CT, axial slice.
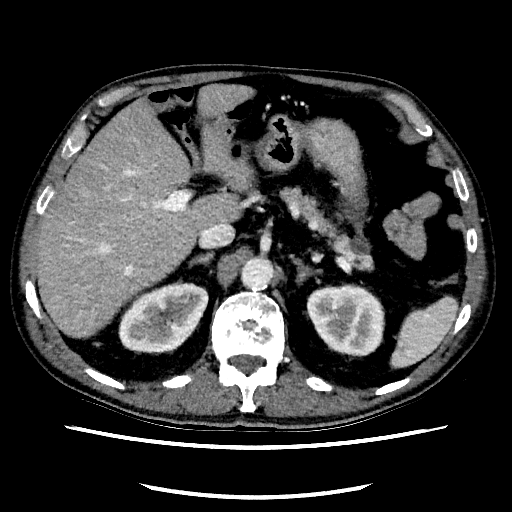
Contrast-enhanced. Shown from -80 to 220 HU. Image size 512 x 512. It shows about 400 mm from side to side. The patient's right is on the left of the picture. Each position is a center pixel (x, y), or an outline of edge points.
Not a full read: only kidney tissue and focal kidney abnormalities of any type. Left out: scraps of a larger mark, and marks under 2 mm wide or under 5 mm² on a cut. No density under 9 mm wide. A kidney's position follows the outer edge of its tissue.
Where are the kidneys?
Right kidney tissue: outline (177, 283) (188, 283) (197, 285) (198, 287) (205, 289) (208, 293) (209, 301) (193, 332) (180, 346) (170, 351) (133, 351) (132, 349) (125, 347) (122, 340) (120, 339) (119, 326) (124, 312) (128, 309) (133, 301) (140, 297) (142, 294) (149, 293) (154, 291) (155, 289) (162, 288) (165, 285), cut through its upper pole. Left kidney tissue: outline (344, 285) (355, 285) (356, 287) (365, 288) (367, 291) (374, 294) (378, 298) (381, 305) (383, 306) (383, 339) (381, 340) (379, 346) (369, 355) (366, 356) (353, 356) (348, 355) (347, 353) (334, 351) (324, 342) (324, 340) (316, 332) (315, 326) (312, 323) (310, 316) (308, 315) (307, 301) (308, 297) (312, 292) (320, 288) (343, 287), cut through its upper pole.
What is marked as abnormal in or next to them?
No focal abnormality is marked in either kidney on this image.